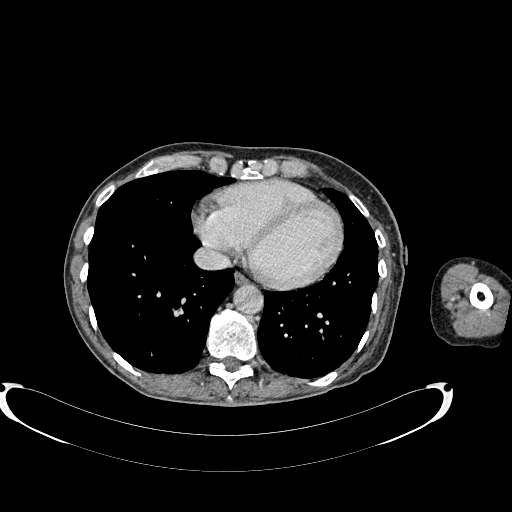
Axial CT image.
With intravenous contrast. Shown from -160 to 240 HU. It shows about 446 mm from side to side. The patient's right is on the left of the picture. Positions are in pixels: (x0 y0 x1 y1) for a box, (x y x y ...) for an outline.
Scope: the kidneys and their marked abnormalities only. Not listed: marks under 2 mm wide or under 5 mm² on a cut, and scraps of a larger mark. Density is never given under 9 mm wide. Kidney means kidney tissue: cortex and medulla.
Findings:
No kidney is on this slice, which lies about 8 cm above the level of the kidneys.